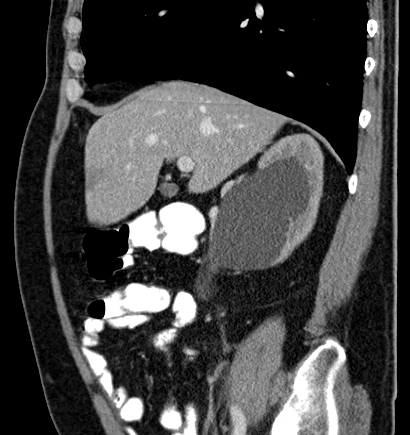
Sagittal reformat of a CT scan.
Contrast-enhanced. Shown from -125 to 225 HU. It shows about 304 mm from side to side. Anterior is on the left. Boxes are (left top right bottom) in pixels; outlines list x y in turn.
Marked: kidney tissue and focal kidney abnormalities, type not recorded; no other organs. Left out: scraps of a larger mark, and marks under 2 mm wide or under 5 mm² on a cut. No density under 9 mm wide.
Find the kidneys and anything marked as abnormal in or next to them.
Right kidney (258 132 326 261).
The right kidney shows no marked lesion here.